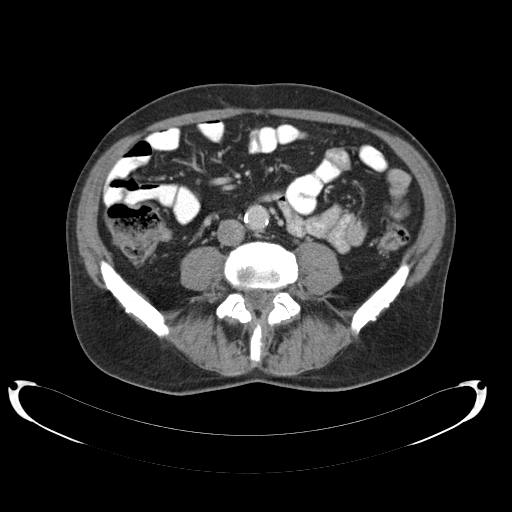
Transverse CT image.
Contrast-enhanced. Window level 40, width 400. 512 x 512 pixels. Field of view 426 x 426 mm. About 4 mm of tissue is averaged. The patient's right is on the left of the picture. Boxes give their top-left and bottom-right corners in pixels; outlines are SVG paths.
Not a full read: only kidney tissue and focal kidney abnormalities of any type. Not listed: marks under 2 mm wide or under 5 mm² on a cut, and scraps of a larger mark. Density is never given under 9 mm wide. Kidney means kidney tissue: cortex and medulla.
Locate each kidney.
The slice lies below the level of the kidneys, by less than 3 cm; no kidney tissue is cut.
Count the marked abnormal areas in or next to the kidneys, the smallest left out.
None.